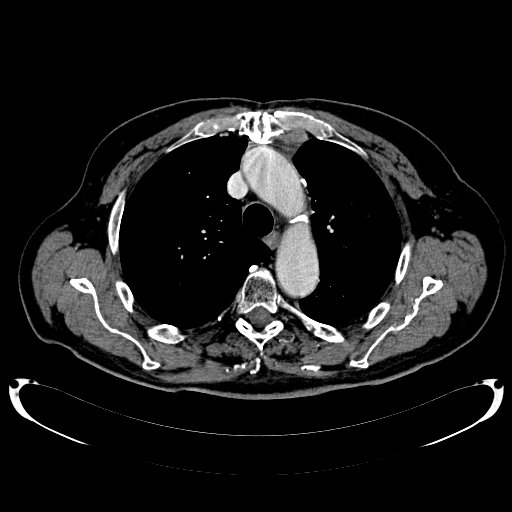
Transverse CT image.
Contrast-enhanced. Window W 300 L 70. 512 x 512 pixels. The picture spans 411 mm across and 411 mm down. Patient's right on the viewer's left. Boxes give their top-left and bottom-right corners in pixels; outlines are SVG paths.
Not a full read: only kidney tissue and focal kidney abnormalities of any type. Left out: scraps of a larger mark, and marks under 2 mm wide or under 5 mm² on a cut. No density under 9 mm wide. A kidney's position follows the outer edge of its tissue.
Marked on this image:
No kidney is on this slice, which lies about 20 cm above the level of the kidneys.